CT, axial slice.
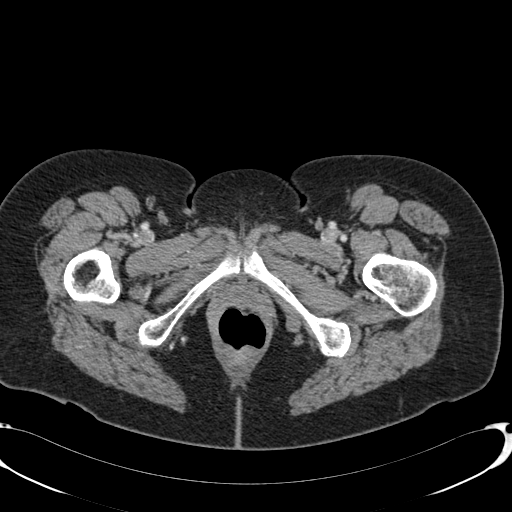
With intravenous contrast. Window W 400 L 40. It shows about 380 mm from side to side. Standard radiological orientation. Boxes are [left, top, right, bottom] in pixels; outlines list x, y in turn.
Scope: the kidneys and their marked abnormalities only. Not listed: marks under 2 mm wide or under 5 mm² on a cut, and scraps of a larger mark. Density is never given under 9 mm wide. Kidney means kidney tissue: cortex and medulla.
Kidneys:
No kidney is on this slice, which lies roughly 20 cm below the level of the kidneys.